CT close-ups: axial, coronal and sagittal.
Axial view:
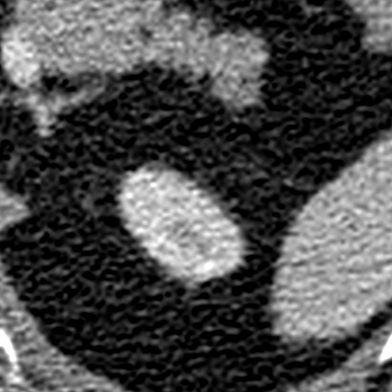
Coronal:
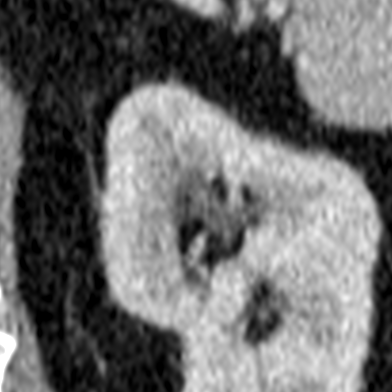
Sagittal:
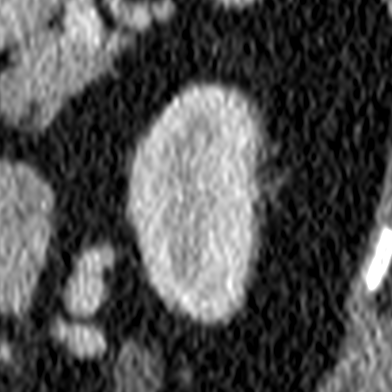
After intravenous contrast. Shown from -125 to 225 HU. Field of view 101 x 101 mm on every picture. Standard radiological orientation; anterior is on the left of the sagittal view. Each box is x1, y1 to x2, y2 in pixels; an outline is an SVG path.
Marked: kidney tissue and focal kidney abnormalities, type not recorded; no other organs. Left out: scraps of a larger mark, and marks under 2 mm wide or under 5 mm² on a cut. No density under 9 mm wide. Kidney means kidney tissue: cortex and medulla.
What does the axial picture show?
Left kidney tissue: x1=120 y1=171 x2=246 y2=282, at the level of its upper pole.
No focal abnormality is marked in the left kidney on this image.
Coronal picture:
Left kidney tissue: x1=99 y1=80 x2=384 y2=391 (cut off by the picture's edge).
The left kidney shows no marked lesion here.
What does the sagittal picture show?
Left kidney tissue: x1=128 y1=81 x2=261 y2=324.
The left kidney shows no marked lesion here.